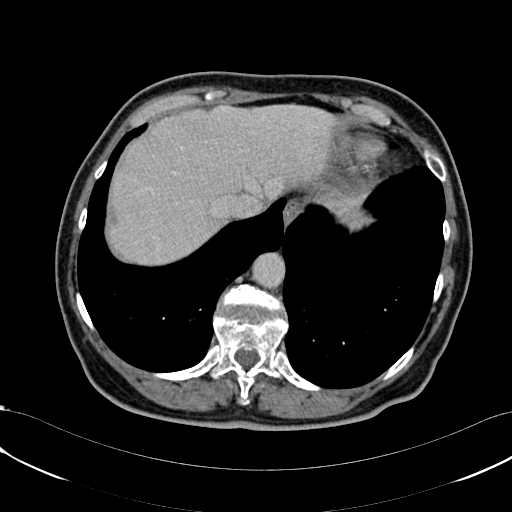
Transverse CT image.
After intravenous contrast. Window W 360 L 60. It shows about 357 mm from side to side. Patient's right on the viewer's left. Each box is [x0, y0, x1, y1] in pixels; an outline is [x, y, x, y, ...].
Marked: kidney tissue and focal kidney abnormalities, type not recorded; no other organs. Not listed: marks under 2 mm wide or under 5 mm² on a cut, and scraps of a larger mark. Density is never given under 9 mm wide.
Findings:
The slice lies above the level of the kidneys, by roughly 6 cm; no kidney tissue is cut.